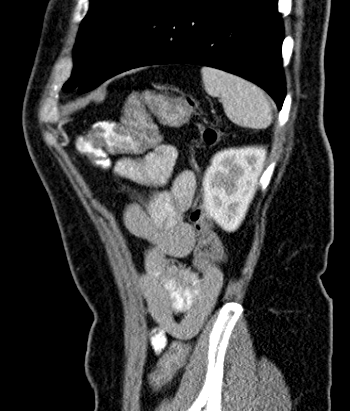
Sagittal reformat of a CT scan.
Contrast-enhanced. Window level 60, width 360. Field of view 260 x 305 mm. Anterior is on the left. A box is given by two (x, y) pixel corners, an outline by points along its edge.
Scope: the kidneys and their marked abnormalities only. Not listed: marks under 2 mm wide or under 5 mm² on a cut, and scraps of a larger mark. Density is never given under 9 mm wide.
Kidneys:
Left kidney tissue: (201, 146)-(267, 231).
No focal lesion is recorded in the left kidney on this cut.